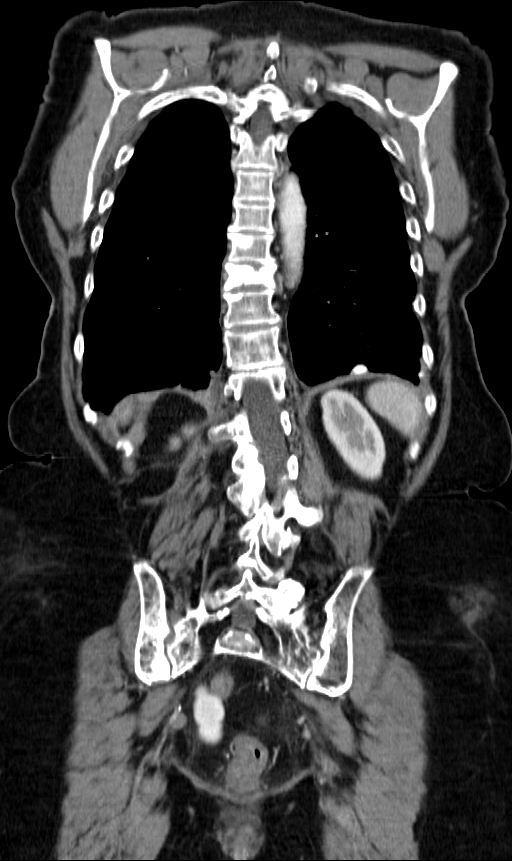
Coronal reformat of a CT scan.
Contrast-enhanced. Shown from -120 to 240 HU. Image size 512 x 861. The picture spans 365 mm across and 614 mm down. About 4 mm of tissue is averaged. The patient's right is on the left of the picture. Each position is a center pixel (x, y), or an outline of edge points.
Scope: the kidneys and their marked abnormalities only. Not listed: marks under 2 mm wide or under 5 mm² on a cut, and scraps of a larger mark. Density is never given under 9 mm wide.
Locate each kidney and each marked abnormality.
Right kidney tissue: in two parts, center (175, 443) and center (189, 431). Left kidney tissue: outline (328, 389) (342, 389) (344, 391) (351, 393) (368, 411) (368, 413) (379, 428) (384, 441) (385, 460) (382, 469) (382, 475) (377, 479) (365, 479) (354, 472) (345, 463) (331, 442) (324, 427) (323, 411) (321, 406) (323, 395).
The left kidney shows no marked focal abnormality here.